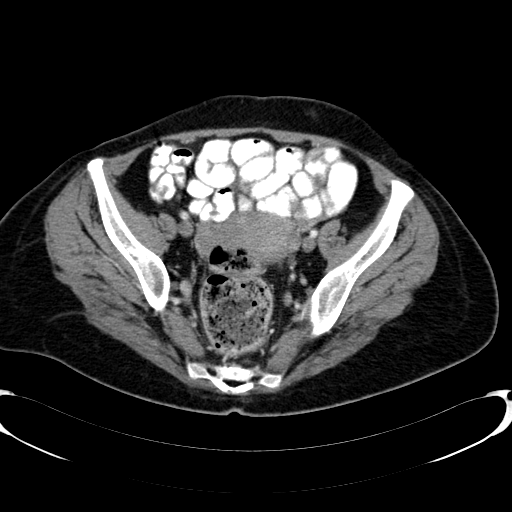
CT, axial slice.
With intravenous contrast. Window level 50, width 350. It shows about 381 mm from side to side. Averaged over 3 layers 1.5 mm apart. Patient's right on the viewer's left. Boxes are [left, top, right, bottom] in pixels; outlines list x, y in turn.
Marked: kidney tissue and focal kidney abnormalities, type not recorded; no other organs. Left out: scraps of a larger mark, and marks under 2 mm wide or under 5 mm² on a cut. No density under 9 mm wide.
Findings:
This slice is about 10 cm below the level of the kidneys and shows no kidney.